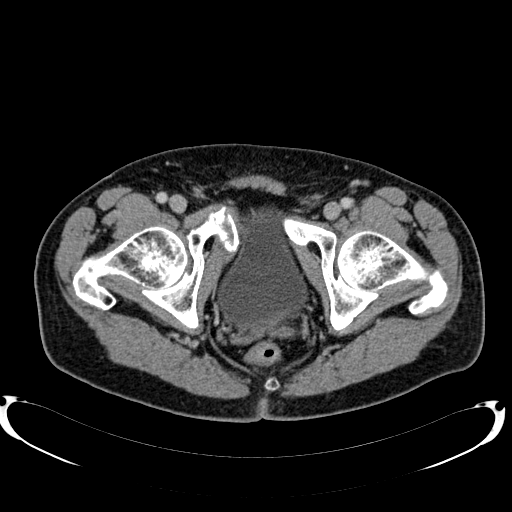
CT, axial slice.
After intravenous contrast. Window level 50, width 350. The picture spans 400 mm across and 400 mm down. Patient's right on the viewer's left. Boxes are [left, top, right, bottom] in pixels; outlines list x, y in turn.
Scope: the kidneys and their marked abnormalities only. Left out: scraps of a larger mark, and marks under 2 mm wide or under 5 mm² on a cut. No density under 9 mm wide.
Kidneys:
No kidney is on this slice, which lies roughly 18 cm below the level of the kidneys.